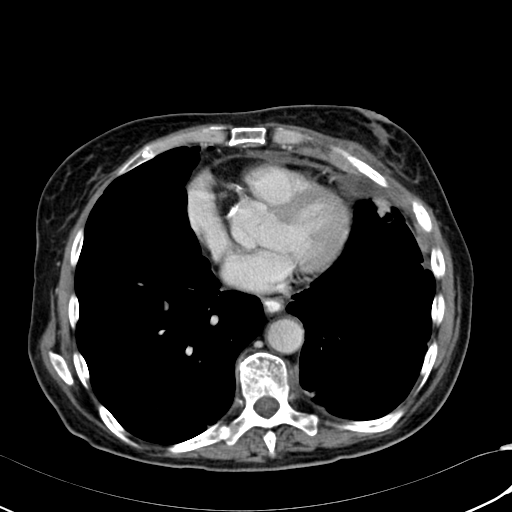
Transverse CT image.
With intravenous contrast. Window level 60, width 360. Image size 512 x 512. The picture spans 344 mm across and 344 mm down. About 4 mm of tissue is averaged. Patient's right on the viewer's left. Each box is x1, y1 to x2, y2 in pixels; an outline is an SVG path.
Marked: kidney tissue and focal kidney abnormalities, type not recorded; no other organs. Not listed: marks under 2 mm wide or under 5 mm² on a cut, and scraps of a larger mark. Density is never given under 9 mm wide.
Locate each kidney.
No kidney is on this slice, which lies about 8 cm above the level of the kidneys.
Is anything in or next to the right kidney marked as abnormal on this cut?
No.
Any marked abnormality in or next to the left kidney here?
No.